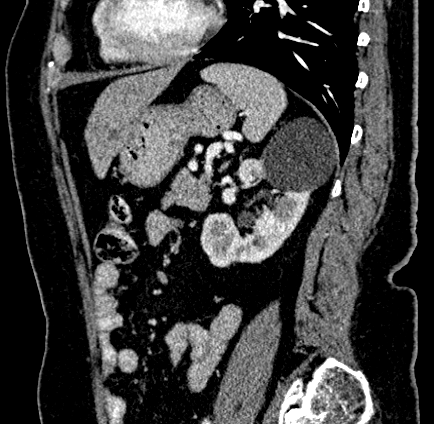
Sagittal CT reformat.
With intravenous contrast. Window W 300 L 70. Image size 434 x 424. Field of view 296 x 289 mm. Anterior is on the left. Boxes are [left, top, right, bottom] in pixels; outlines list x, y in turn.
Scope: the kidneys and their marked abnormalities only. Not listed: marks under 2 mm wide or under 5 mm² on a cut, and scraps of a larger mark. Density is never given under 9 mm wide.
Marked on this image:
Left kidney tissue: in two parts, outline [280, 189, 289, 192, 311, 192, 308, 206, 303, 216, 282, 247, 272, 256, 260, 263, 237, 262, 226, 268, 218, 268, 214, 266, 202, 249, 200, 242, 201, 232, 205, 220, 211, 214, 229, 214, 240, 236, 245, 238, 252, 231, 255, 230, 259, 222, 260, 216, 270, 209, 277, 199, 283, 195, 279, 190] and outline [261, 157, 263, 159, 264, 164, 264, 174, 263, 175, 266, 179, 265, 180, 255, 180, 255, 179, 253, 181, 253, 183, 241, 181, 239, 178, 239, 168, 242, 162, 247, 159, 256, 161].
- Lesion of the left kidney, 0.6 x 0.5 cm, at [251, 237, 260, 248].
- 5.4 x 4.8 cm lesion of the left kidney, posterior part, outline [302, 116, 309, 116, 325, 126, 334, 144, 336, 152, 336, 166, 330, 177, 319, 187, 309, 192, 288, 192, 272, 184, 263, 176, 264, 166, 262, 156, 270, 141, 279, 129, 286, 123]; mean about 5 HU, close to water in density, hypodense to the adjacent parenchyma (115 HU).